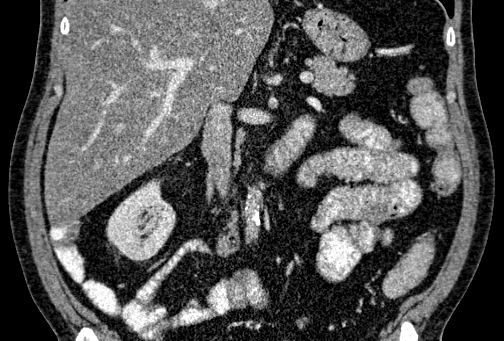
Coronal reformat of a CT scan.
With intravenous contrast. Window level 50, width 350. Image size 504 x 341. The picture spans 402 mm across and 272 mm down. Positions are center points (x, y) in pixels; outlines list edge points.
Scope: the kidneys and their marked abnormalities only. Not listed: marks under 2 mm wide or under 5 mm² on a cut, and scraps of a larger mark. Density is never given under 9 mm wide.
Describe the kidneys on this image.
Right kidney tissue: outline (150, 181) (157, 181) (159, 184) (160, 196) (172, 207) (175, 216) (174, 228) (173, 232) (170, 234) (167, 241) (157, 254) (145, 261) (134, 261) (126, 257) (110, 242) (106, 230) (108, 228) (109, 219) (116, 208) (126, 198). The left kidney is not seen on this cut.
No focal lesion is recorded in the right kidney on this cut.